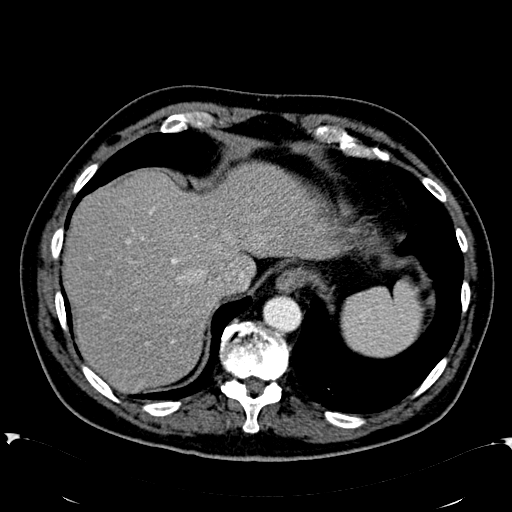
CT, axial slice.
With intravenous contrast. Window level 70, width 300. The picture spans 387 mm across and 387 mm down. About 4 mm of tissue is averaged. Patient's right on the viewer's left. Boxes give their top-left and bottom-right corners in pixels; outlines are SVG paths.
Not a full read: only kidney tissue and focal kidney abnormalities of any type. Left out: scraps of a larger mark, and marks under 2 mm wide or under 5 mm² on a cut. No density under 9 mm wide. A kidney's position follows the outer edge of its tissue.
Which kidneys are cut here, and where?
The slice lies above the level of the kidneys, by about 3 cm; no kidney tissue is cut.
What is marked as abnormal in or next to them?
None.